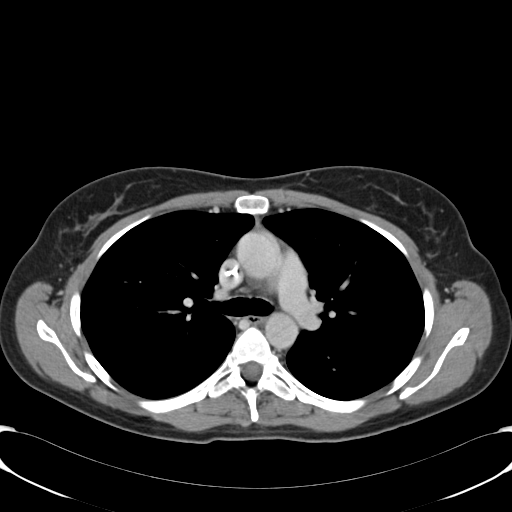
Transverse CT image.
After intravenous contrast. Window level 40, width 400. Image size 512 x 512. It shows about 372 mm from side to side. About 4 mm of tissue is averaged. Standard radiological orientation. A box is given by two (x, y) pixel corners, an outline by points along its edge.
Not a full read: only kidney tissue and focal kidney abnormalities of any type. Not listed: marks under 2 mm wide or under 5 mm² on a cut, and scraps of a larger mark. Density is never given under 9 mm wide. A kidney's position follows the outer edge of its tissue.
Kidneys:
No kidney is on this slice, which lies roughly 13 cm above the level of the kidneys.